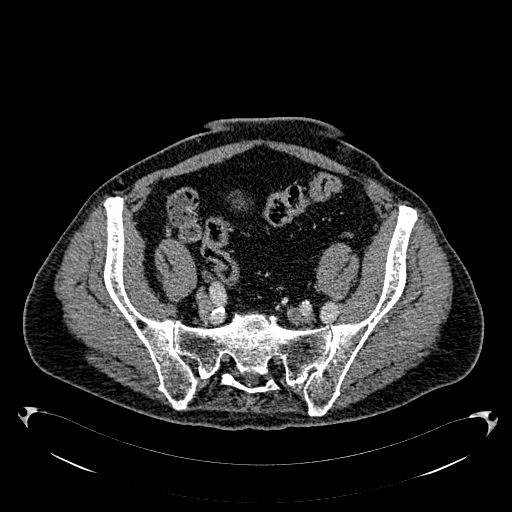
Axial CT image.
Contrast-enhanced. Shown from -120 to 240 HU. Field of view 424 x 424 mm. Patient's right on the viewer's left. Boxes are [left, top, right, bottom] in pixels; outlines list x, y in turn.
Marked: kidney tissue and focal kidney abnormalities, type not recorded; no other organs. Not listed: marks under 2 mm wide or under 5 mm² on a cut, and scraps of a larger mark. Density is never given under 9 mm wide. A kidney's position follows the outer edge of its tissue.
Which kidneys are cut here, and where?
No kidney is on this slice, which lies roughly 9 cm below the level of the kidney.
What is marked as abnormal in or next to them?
None.